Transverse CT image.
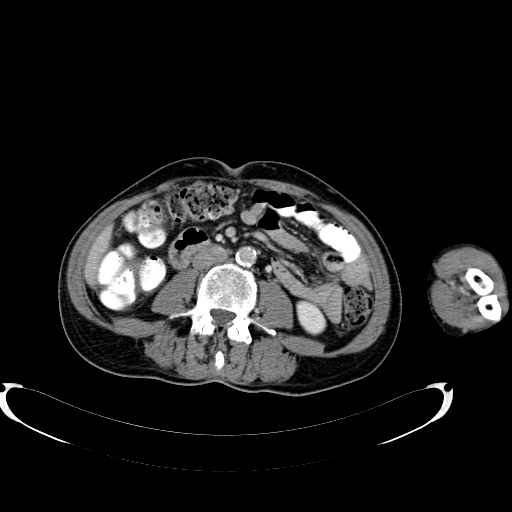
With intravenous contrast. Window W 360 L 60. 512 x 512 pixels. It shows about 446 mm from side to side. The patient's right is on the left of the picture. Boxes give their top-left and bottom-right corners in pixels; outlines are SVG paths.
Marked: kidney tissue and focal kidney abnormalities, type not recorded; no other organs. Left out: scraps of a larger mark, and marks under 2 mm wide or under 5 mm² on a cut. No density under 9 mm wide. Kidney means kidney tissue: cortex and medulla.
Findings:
The right kidney is not seen on this cut. Left kidney tissue: outline M303 301H306L317 307L321 311L325 319V328L317 334L308 333L303 328L298 319L297 304L299 302Z; the slice crosses its lower pole.